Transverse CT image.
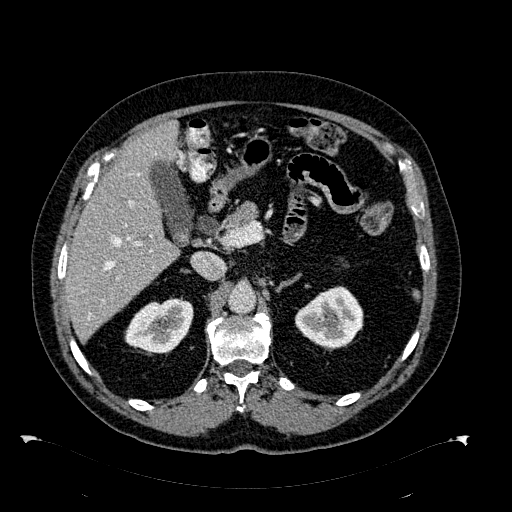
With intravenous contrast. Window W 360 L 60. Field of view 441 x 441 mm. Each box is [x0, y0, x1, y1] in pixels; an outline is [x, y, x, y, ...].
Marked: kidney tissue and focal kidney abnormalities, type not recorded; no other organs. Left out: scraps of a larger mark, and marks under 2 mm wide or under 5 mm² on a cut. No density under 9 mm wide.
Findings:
The right renal parenchyma is at [123, 298, 195, 355]. Left kidney [294, 285, 365, 350]; the slice crosses its upper third.
No abnormality is recorded in either kidney on this cut.